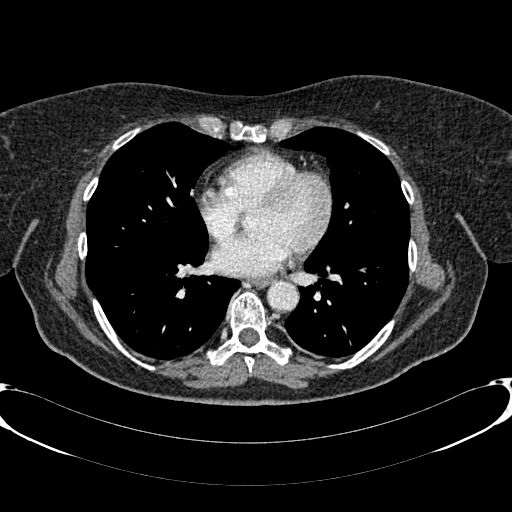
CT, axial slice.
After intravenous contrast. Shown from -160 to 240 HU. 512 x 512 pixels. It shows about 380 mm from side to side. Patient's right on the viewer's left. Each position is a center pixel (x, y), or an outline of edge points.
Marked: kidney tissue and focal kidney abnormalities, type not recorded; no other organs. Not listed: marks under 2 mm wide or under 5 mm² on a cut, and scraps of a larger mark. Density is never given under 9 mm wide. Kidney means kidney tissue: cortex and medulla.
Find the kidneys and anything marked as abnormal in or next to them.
This slice is roughly 12 cm above the level of the kidney and shows no kidney.